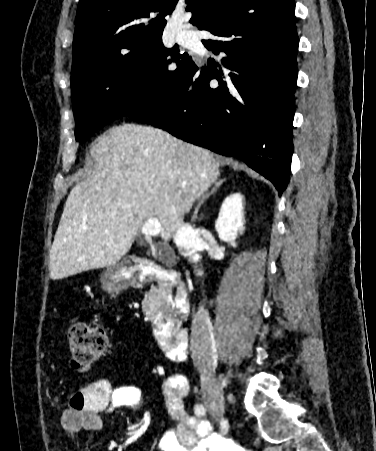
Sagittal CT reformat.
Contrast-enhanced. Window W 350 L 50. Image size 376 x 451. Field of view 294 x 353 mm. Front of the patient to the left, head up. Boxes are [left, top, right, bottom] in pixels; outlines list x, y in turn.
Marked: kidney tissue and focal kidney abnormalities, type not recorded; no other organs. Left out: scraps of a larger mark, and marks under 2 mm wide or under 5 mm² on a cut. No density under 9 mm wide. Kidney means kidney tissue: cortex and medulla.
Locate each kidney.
Right kidney tissue: [215, 192, 246, 243].
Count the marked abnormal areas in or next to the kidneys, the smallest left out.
None.
The right kidney shows no marked focal lesion here.